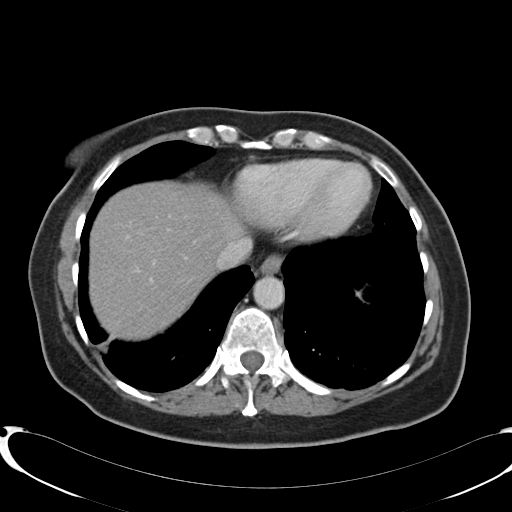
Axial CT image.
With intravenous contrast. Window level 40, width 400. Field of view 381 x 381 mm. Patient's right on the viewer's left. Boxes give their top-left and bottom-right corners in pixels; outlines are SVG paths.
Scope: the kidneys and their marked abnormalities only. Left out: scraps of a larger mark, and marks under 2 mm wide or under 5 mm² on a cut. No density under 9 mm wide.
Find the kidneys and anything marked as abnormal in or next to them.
This slice is roughly 4 cm above the level of the kidneys and shows no kidney.